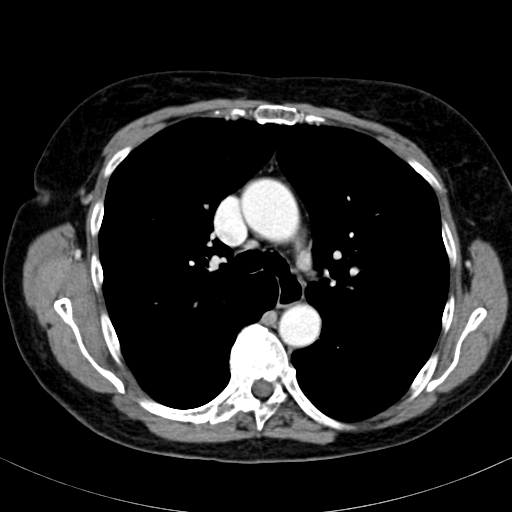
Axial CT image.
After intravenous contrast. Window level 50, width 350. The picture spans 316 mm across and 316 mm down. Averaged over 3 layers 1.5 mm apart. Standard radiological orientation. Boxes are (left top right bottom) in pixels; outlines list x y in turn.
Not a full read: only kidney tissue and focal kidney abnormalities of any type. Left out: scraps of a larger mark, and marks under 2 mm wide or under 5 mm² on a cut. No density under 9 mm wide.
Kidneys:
The slice lies above the level of the kidneys, by about 10 cm; no kidney tissue is cut.